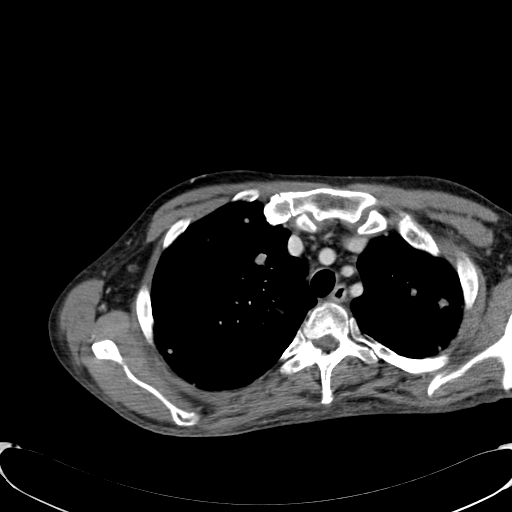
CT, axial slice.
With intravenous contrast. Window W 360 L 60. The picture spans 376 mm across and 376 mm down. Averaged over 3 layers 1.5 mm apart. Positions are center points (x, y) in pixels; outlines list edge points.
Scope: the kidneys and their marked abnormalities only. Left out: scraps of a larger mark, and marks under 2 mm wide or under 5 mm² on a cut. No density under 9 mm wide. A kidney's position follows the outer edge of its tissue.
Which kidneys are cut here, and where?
The slice lies above the level of the kidneys, by roughly 21 cm; no kidney tissue is cut.
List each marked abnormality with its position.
None.